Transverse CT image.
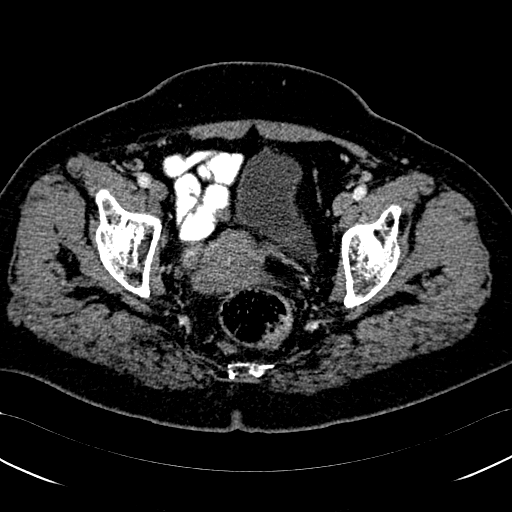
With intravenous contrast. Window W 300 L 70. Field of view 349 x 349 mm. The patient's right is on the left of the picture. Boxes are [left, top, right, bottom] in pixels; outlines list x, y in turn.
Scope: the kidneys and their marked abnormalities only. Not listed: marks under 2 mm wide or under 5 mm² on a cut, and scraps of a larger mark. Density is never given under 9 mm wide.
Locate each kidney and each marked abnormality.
No kidney is on this slice, which lies about 13 cm below the level of the kidneys.